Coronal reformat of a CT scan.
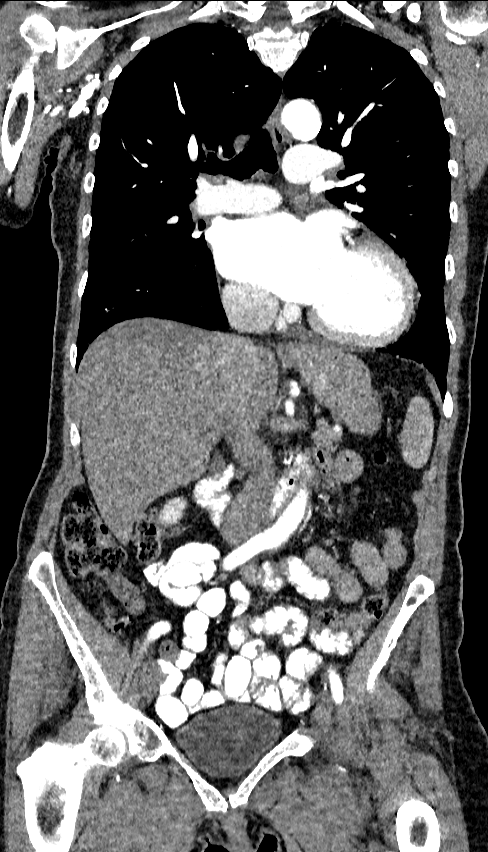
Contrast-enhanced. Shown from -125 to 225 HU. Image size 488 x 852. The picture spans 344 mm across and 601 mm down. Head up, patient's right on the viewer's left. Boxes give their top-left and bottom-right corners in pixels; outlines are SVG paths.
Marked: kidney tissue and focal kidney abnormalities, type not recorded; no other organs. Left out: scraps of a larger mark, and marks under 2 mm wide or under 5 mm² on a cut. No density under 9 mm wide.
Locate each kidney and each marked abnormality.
Right kidney x1=160 y1=496 x2=188 y2=524. The left kidney is not seen on this cut.
No focal lesion is recorded in the right kidney on this cut.